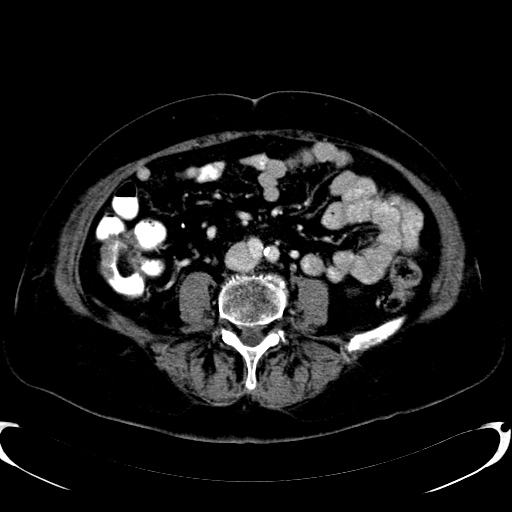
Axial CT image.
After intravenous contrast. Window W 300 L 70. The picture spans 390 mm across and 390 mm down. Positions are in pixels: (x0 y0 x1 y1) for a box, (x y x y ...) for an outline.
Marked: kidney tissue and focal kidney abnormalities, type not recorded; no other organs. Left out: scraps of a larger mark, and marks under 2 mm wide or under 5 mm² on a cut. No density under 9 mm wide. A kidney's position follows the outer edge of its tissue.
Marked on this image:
This slice is less than 3 cm below the level of the kidney and shows no kidney.